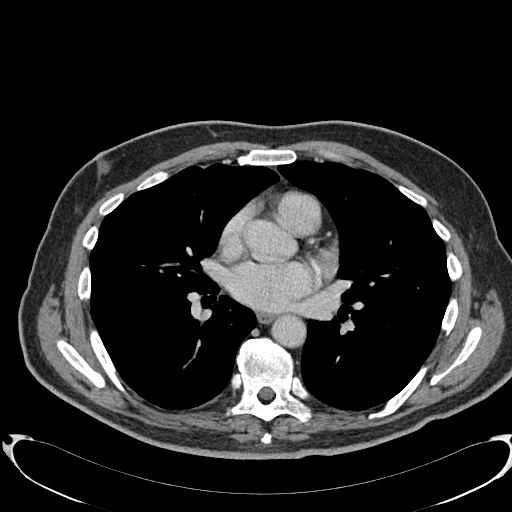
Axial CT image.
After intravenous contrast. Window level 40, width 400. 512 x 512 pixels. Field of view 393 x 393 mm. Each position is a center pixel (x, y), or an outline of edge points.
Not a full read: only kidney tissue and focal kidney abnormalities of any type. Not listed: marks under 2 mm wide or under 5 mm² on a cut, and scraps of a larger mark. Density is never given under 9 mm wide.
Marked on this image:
The slice lies above the level of the kidneys, by about 15 cm; no kidney tissue is cut.